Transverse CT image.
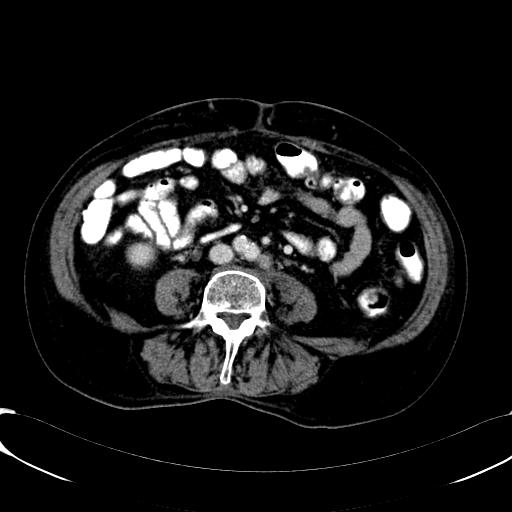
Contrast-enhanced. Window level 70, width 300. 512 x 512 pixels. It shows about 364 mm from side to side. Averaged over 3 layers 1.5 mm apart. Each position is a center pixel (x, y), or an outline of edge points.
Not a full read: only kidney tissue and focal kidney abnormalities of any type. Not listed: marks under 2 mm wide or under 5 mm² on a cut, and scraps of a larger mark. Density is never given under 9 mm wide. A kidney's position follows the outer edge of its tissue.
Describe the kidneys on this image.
Right kidney tissue: outline (136, 245) (143, 245) (153, 248) (155, 251) (155, 255) (153, 259) (146, 264) (133, 263) (128, 258) (128, 251) (131, 247), cut through its lower pole. The left kidney is not seen on this cut.
No focal abnormality is marked in the right kidney on this image.